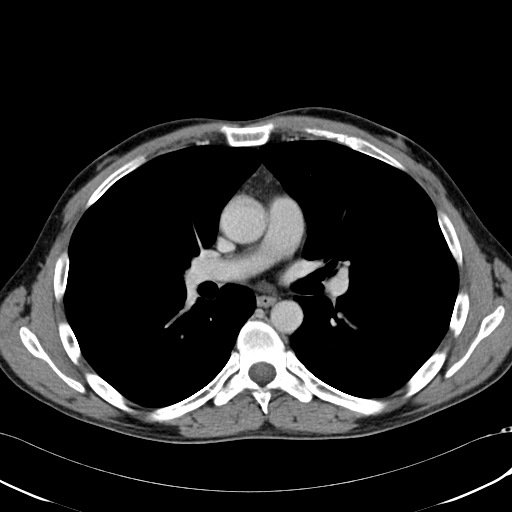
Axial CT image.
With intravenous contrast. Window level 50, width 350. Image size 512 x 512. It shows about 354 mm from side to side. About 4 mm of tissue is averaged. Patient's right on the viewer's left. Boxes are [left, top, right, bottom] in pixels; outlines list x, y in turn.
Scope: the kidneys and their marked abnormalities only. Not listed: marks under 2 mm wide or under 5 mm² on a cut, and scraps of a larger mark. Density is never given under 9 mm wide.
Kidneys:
The slice lies above the level of the kidneys, by roughly 16 cm; no kidney tissue is cut.